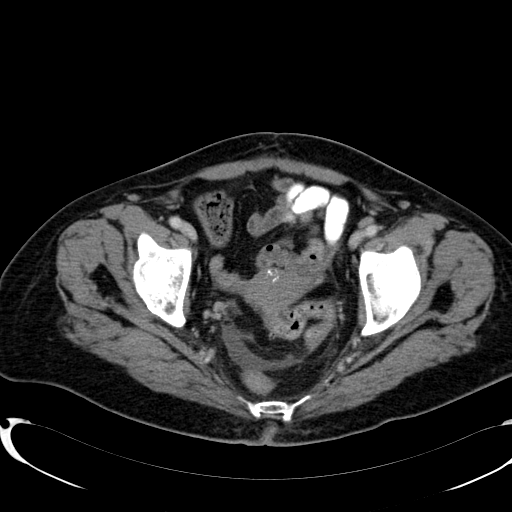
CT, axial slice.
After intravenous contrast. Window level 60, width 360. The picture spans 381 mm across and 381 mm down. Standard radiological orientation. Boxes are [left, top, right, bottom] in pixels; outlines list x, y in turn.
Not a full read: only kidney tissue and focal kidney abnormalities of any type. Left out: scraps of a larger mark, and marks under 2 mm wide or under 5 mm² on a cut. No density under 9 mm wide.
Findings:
This slice is roughly 13 cm below the level of the kidneys and shows no kidney.